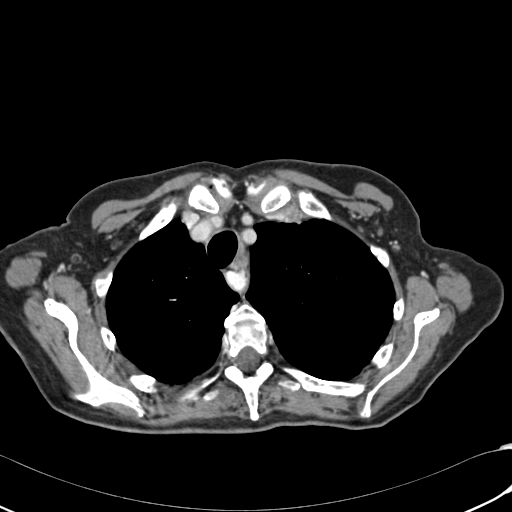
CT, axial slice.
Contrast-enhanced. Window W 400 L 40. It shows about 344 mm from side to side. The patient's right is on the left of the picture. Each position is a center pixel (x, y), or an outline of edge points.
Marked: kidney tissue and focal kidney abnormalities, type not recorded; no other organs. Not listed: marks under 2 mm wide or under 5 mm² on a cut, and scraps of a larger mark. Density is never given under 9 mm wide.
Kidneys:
No kidney is on this slice, which lies about 19 cm above the level of the kidneys.